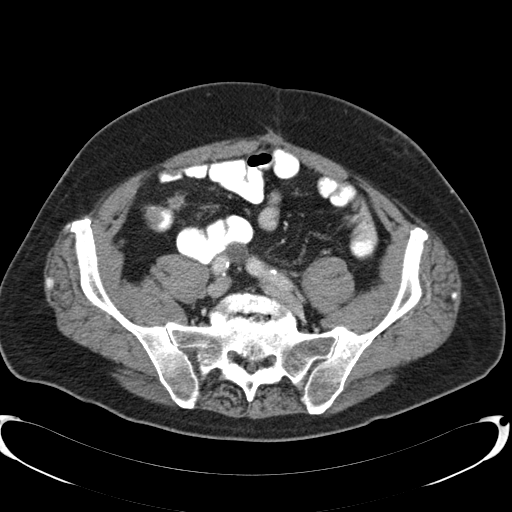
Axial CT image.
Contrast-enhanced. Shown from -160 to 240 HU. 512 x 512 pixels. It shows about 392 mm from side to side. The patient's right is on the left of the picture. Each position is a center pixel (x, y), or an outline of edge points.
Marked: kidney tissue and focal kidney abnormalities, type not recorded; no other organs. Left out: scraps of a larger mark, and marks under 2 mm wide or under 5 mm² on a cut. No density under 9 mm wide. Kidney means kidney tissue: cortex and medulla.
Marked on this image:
The slice lies below the level of the kidneys, by about 6 cm; no kidney tissue is cut.